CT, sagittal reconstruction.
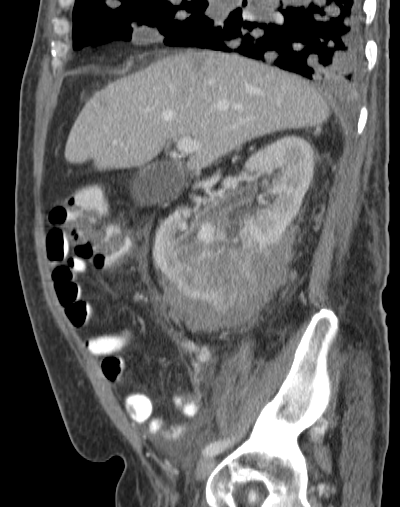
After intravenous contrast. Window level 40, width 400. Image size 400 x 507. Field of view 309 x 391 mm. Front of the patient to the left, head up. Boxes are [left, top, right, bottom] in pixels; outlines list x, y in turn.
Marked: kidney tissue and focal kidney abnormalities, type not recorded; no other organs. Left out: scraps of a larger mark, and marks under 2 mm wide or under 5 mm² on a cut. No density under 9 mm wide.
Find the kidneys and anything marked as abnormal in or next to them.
Right kidney tissue: in two parts, outline [179, 208, 183, 208, 184, 214, 186, 216, 193, 219, 200, 220, 201, 223, 191, 225, 193, 227, 198, 227, 199, 228, 197, 231, 183, 231, 180, 233, 181, 235, 179, 236, 195, 237, 196, 241, 189, 238, 185, 238, 181, 243, 175, 243, 173, 245, 169, 245, 166, 249, 154, 252, 157, 229, 162, 222, 176, 209] and outline [284, 136, 300, 136, 303, 138, 309, 143, 315, 157, 314, 174, 312, 181, 309, 190, 303, 198, 301, 209, 293, 223, 294, 225, 282, 233, 278, 237, 278, 241, 268, 245, 256, 243, 249, 235, 228, 235, 226, 233, 227, 229, 252, 218, 258, 212, 269, 206, 275, 199, 277, 189, 281, 180, 284, 177, 284, 176, 279, 170, 283, 168, 281, 167, 277, 167, 269, 171, 252, 172, 246, 168, 246, 163, 252, 154, 255, 154, 259, 150, 270, 145].
| Finding | Site and notes | Size | Density | Location |
|---|---|---|---|---|
| focal lesion, right kidney | - | 128 mm | average density 60 HU, hypodense to the adjacent parenchyma (100 HU) | outline [191, 224, 228, 224, 224, 229, 230, 235, 250, 235, 254, 241, 264, 245, 277, 241, 278, 236, 282, 232, 292, 226, 298, 226, 300, 235, 293, 241, 293, 246, 291, 249, 294, 255, 287, 265, 290, 267, 291, 270, 293, 270, 296, 273, 296, 284, 285, 284, 281, 288, 278, 288, 270, 292, 269, 292, 274, 296, 274, 299, 267, 301, 264, 305, 265, 308, 254, 316, 256, 320, 251, 322, 254, 323, 258, 323, 255, 325, 243, 326, 229, 330, 199, 332, 186, 327, 184, 325, 185, 322, 181, 319, 160, 319, 169, 307, 166, 305, 159, 305, 156, 300, 161, 299, 163, 296, 160, 289, 162, 282, 162, 272, 159, 270, 158, 263, 153, 253, 161, 249, 165, 249, 167, 245, 171, 245, 173, 243, 180, 243, 183, 241, 195, 241, 195, 234, 197, 230, 200, 229, 196, 227, 191, 227] |